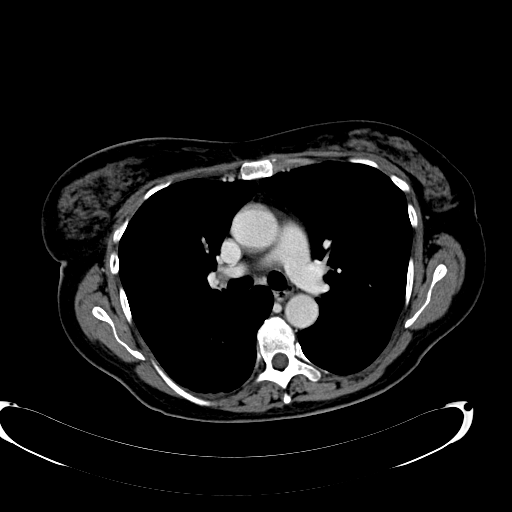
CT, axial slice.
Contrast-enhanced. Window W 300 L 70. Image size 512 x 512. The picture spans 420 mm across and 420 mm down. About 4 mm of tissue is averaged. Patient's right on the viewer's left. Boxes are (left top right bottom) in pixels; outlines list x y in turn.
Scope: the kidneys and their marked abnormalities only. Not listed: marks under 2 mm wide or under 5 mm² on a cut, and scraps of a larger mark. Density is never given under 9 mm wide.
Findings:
The slice lies above the level of the kidneys, by roughly 15 cm; no kidney tissue is cut.